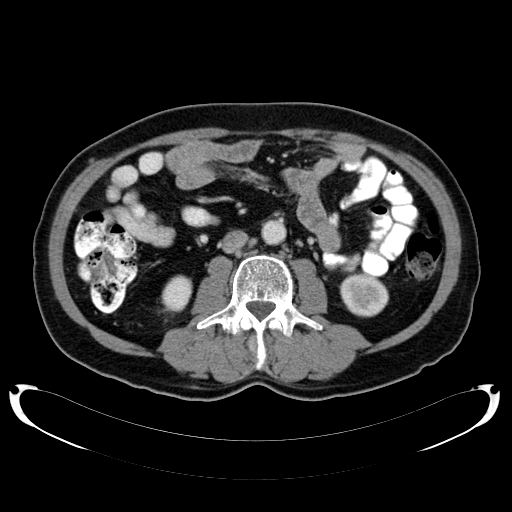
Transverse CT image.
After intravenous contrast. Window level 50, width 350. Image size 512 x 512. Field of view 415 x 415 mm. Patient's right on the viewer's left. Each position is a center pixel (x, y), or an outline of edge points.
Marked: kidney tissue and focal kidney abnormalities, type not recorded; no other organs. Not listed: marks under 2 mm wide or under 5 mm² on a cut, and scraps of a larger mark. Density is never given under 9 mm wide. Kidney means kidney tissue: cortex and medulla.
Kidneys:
Right kidney tissue: outline (179, 276) (183, 276) (184, 278) (188, 279) (190, 281) (191, 292) (186, 305) (183, 308) (181, 308) (180, 310) (173, 310) (172, 308) (167, 308) (165, 306) (164, 293) (165, 289) (170, 281) (175, 278) (178, 278), cut through its lower pole. Left kidney tissue: outline (352, 275) (364, 275) (367, 278) (379, 280) (386, 287) (387, 291) (389, 292) (389, 301) (378, 315) (355, 315) (345, 306) (342, 299) (341, 285) (345, 278), cut through its lower pole.
No abnormality is recorded in either kidney on this cut.